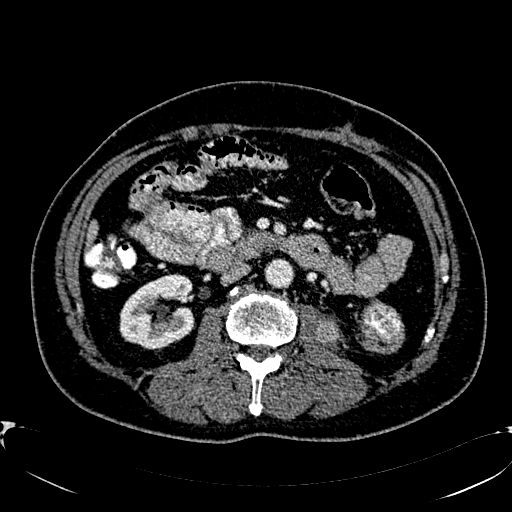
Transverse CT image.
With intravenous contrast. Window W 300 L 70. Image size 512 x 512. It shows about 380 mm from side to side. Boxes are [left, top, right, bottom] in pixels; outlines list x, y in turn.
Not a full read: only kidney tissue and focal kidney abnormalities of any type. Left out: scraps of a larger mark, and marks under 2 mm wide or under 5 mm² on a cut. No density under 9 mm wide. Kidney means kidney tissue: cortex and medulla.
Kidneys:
The right renal parenchyma is at [118, 273, 196, 350]. The left renal fossa holds no kidney.
The right kidney shows no marked abnormality here.